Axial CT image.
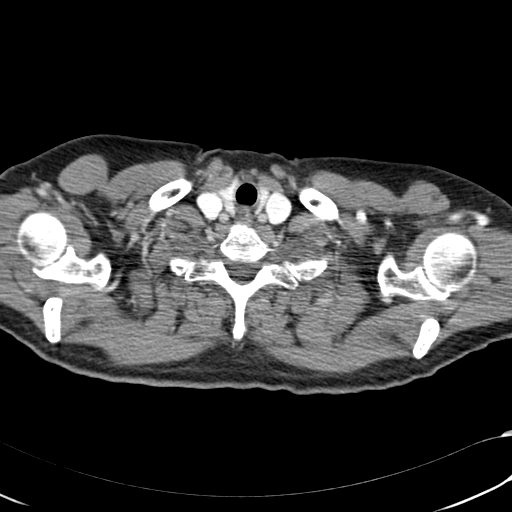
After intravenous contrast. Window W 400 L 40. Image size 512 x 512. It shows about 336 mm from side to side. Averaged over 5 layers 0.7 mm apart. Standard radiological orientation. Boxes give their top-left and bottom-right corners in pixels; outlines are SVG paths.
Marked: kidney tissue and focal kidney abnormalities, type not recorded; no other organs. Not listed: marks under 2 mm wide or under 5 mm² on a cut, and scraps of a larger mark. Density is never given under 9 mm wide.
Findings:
The slice lies above the level of the kidneys, by about 26 cm; no kidney tissue is cut.